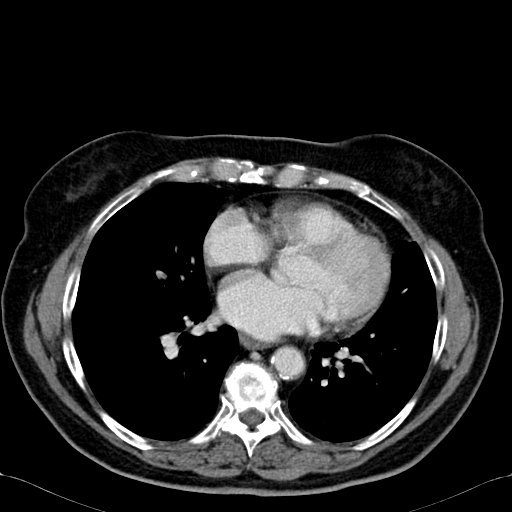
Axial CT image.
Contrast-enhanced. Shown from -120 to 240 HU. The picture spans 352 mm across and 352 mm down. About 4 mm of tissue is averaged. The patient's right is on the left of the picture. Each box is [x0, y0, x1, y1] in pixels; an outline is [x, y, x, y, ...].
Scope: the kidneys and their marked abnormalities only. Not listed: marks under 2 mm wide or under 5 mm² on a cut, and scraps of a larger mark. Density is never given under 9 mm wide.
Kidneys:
The slice lies above the level of the kidney, by roughly 11 cm; no kidney tissue is cut.